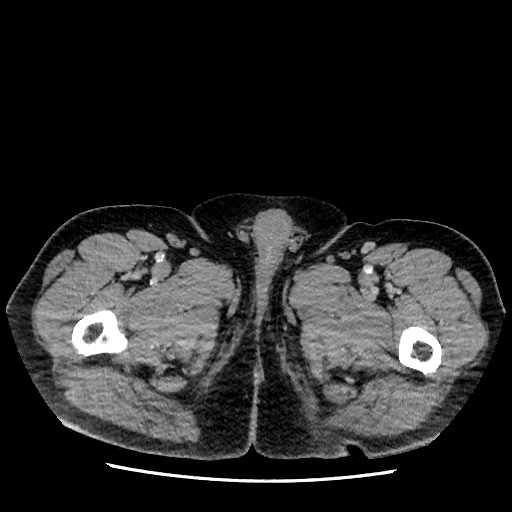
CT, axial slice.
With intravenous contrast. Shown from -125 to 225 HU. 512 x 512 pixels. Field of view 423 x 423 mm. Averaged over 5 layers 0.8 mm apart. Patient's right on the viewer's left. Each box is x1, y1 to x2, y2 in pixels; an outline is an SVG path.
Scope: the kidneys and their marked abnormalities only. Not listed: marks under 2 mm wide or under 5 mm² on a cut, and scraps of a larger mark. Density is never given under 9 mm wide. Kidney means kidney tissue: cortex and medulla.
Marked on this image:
No kidney is on this slice, which lies roughly 22 cm below the level of the kidneys.